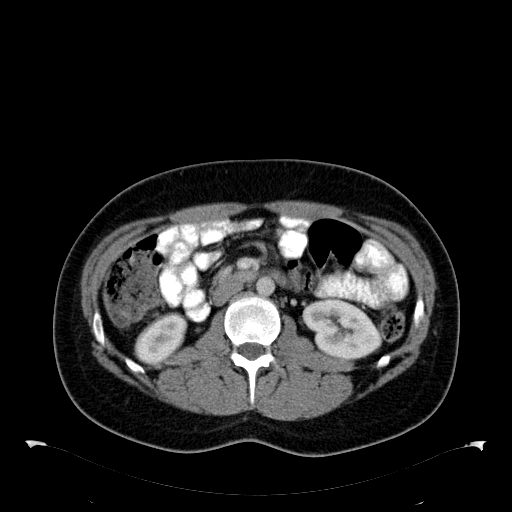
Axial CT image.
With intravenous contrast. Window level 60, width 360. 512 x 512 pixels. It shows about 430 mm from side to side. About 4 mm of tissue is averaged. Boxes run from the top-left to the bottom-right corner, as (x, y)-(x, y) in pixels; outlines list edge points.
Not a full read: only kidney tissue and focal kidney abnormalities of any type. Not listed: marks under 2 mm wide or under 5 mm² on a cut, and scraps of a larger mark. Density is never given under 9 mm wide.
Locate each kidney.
The right renal parenchyma is at (133, 311)-(189, 370), at the level of its lower third. Left kidney (302, 297)-(384, 362).
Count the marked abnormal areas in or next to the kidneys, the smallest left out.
None.
No focal abnormality is marked in either kidney on this image.